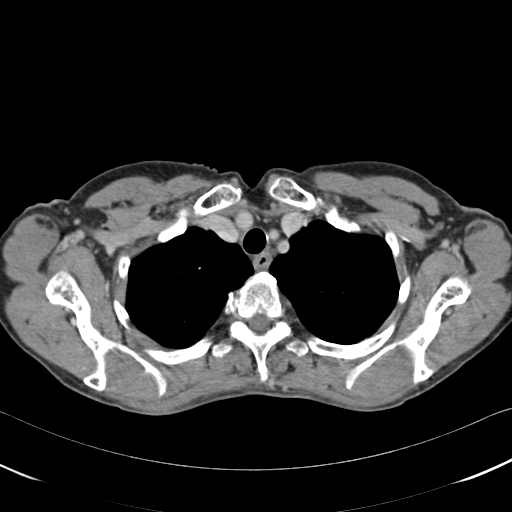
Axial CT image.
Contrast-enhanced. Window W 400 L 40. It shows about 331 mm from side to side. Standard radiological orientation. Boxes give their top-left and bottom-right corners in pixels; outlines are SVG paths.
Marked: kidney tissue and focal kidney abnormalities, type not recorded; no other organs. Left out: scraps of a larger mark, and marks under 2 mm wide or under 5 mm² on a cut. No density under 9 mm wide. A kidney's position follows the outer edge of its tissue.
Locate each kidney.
No kidney is on this slice, which lies roughly 21 cm above the level of the kidneys.
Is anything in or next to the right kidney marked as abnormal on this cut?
No.
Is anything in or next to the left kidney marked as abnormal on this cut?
No.